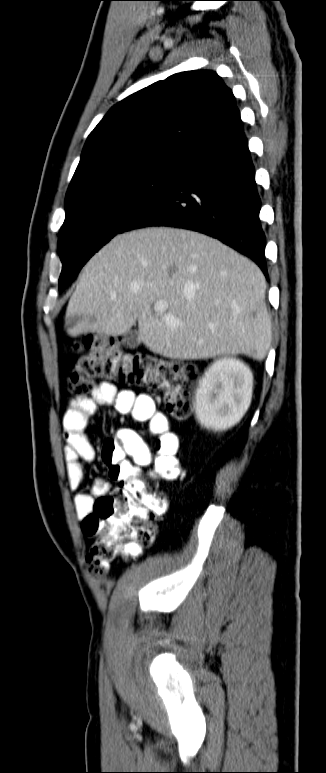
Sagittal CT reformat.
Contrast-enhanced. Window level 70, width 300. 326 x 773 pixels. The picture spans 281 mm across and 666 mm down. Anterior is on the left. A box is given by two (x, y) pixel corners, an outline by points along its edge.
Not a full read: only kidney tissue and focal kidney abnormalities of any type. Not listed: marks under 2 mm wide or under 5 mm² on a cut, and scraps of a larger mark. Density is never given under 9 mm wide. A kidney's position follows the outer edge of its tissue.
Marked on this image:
Right kidney tissue: (191, 355)-(255, 434).
No focal abnormality is recorded in the right kidney on this cut.